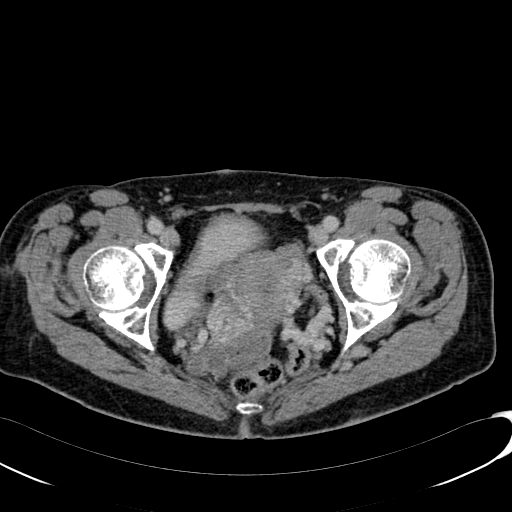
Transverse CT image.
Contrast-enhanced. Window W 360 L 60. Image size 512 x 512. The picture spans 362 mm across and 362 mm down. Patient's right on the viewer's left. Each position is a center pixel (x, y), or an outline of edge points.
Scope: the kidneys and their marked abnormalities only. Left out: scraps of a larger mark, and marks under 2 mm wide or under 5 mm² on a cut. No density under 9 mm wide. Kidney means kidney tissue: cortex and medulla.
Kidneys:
This slice is about 18 cm below the level of the kidneys and shows no kidney.